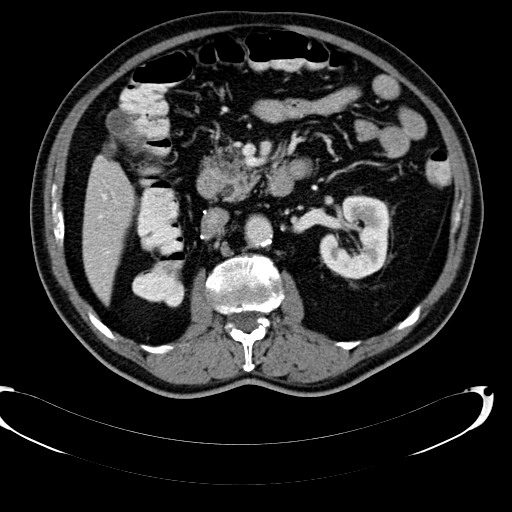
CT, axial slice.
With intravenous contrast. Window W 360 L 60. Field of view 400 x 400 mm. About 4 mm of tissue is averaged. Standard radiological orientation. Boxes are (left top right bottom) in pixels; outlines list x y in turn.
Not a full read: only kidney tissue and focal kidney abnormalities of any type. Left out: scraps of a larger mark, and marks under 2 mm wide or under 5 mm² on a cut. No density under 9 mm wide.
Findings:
The right renal fossa holds no kidney. Left kidney (318 194 392 281).
No focal abnormality is marked in the left kidney on this image.